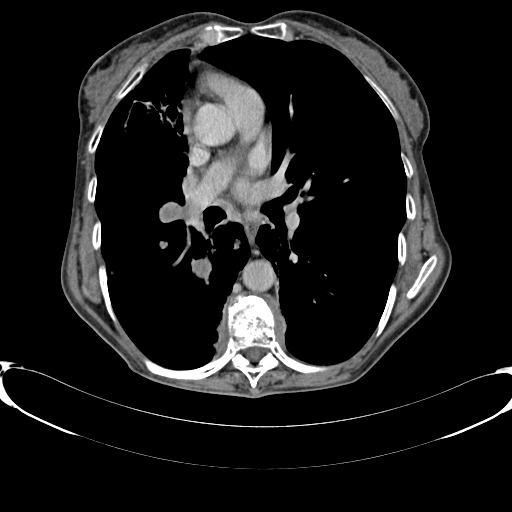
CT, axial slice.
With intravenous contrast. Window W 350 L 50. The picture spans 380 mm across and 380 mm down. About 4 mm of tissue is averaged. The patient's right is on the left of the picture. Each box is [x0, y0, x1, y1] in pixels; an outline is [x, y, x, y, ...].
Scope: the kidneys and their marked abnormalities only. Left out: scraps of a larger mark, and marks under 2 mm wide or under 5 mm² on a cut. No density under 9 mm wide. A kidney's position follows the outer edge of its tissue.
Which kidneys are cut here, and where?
No kidney is on this slice, which lies roughly 9 cm above the level of the kidneys.
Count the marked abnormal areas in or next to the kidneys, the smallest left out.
None.